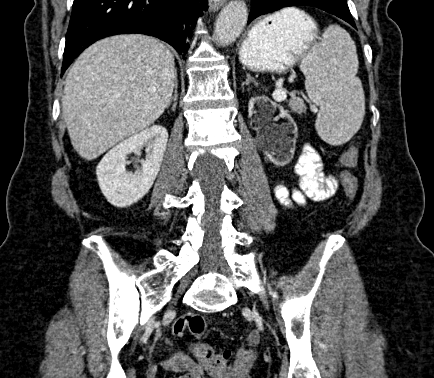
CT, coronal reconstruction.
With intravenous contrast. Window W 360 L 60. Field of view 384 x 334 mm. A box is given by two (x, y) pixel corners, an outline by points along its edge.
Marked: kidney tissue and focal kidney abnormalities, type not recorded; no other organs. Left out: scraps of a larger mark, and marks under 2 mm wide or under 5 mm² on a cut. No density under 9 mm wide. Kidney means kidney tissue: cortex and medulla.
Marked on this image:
The right renal parenchyma is at (95, 123)-(170, 208). Left kidney tissue: in two parts, outline (254, 97) (259, 97) (257, 99) (257, 101) (255, 103) (254, 111) (252, 116) (252, 124) (250, 124) (248, 115) (248, 105) (249, 101) and outline (272, 101) (282, 106) (288, 112) (291, 117) (295, 120) (297, 125) (296, 150) (294, 156) (284, 167) (278, 167) (270, 161) (265, 156) (265, 153) (271, 154) (277, 160) (280, 161) (285, 160) (290, 155) (290, 150) (292, 146) (291, 139) (294, 136) (294, 127) (292, 123) (287, 118) (282, 118) (277, 107) (270, 104).
No focal abnormality is marked in either kidney on this image.